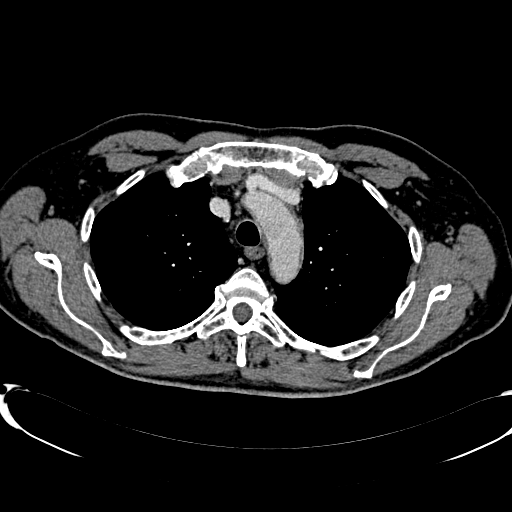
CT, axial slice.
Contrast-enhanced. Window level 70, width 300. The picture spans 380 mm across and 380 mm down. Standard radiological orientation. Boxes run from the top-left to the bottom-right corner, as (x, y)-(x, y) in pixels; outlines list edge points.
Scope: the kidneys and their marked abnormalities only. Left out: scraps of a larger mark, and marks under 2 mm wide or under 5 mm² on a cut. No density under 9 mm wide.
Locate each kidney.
This slice is roughly 25 cm above the level of the kidney and shows no kidney.
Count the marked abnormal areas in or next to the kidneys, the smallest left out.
None.